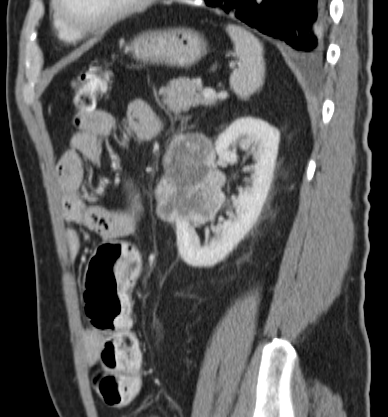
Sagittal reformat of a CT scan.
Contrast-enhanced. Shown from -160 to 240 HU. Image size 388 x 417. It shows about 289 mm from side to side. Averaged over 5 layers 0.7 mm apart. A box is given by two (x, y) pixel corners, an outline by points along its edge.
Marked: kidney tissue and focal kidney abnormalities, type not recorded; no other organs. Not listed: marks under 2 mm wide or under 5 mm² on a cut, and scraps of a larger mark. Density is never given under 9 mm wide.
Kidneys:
Left kidney tissue: outline (238, 117) (256, 117) (272, 125) (279, 133) (277, 158) (270, 193) (265, 198) (262, 210) (252, 228) (228, 255) (216, 264) (211, 266) (192, 266) (185, 261) (179, 252) (177, 243) (176, 223) (193, 223) (198, 234) (199, 241) (203, 244) (210, 244) (211, 238) (216, 228) (222, 224) (225, 219) (236, 209) (235, 204) (237, 196) (241, 188) (247, 186) (243, 182) (248, 181) (250, 178) (255, 153) (251, 147) (240, 147) (238, 145) (237, 147) (233, 146) (231, 148) (235, 154) (235, 163) (233, 164) (227, 163) (219, 155) (215, 155) (214, 150) (214, 144) (223, 131).
The left kidney has an abnormality of 73 x 53 mm, anterior part, outline (176, 133) (202, 133) (212, 141) (214, 145) (216, 161) (213, 166) (217, 170) (224, 172) (225, 175) (224, 185) (222, 187) (224, 202) (221, 208) (216, 213) (215, 220) (213, 222) (207, 222) (204, 224) (179, 222) (174, 228) (165, 222) (163, 222) (156, 214) (156, 187) (163, 176) (163, 160) (165, 156) (166, 146) (171, 141) (171, 137); mean about 65 HU, hypodense to the adjacent parenchyma (145 HU).